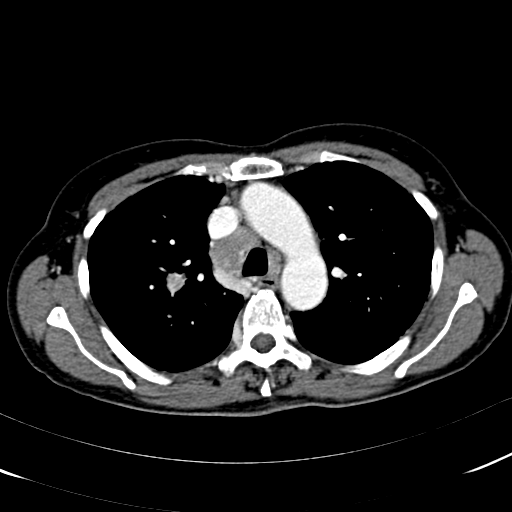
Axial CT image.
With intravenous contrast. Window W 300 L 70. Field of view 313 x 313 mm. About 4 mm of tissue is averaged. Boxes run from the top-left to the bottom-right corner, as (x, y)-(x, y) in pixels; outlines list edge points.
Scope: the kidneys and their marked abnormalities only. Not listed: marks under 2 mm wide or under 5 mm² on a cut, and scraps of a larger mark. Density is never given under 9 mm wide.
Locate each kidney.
The slice lies above the level of the kidneys, by roughly 15 cm; no kidney tissue is cut.
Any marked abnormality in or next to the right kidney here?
No.
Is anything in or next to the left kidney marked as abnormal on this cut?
No.